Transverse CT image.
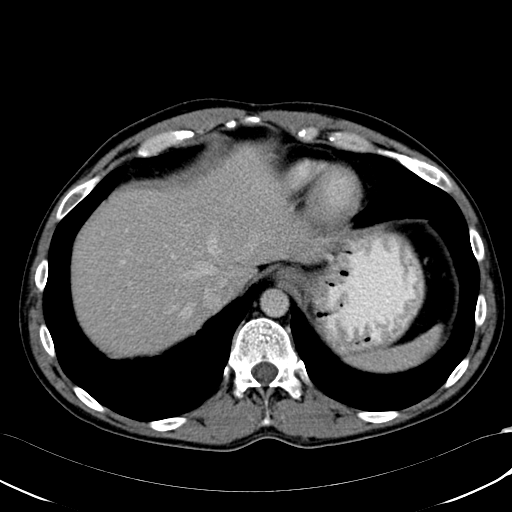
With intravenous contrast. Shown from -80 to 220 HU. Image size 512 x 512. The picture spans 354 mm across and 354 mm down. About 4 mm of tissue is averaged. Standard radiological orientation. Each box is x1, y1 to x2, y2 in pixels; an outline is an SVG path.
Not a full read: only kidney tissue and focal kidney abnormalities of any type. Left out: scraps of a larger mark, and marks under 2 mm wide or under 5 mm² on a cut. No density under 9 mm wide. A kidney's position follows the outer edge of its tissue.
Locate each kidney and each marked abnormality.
No kidney is on this slice, which lies roughly 4 cm above the level of the kidneys.